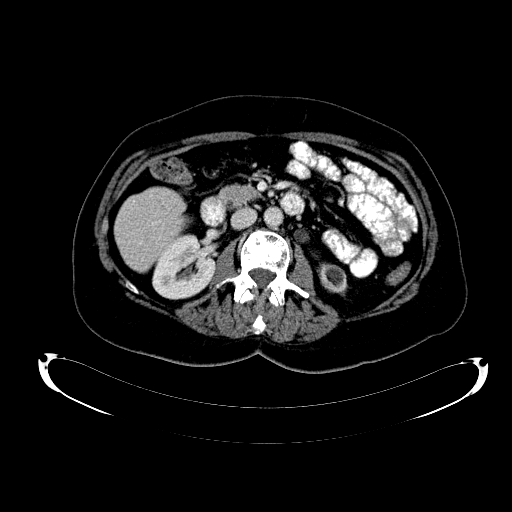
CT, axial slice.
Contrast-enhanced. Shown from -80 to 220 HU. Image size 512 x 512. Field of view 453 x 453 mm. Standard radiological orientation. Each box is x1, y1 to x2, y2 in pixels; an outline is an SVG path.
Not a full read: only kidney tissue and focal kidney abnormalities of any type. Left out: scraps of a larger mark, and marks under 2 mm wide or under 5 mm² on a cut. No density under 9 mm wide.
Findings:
Right kidney tissue: x1=151 y1=233 x2=217 y2=302. Left kidney x1=317 y1=262 x2=349 y2=295, cut through its lower pole.
No lesion is recorded in either kidney on this cut.